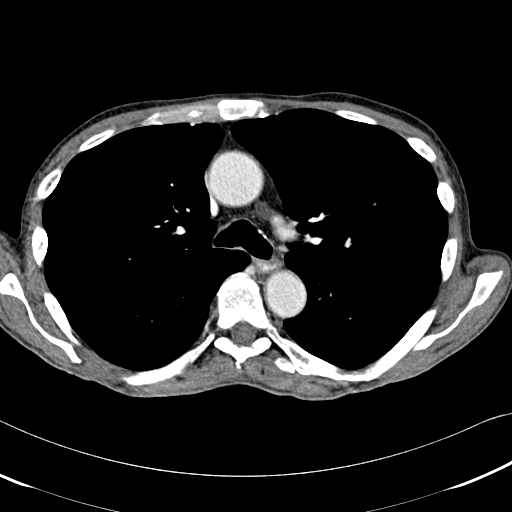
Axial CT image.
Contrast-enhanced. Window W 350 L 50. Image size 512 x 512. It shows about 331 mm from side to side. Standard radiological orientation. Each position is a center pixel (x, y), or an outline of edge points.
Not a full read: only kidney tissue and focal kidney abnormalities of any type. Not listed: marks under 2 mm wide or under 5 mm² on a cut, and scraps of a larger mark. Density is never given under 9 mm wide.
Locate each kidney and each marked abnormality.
This slice is roughly 14 cm above the level of the kidneys and shows no kidney.